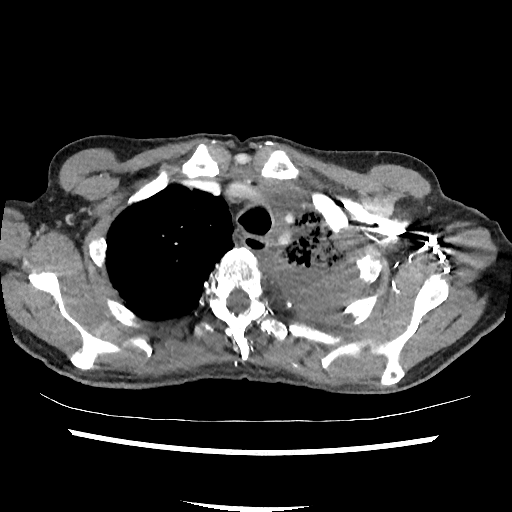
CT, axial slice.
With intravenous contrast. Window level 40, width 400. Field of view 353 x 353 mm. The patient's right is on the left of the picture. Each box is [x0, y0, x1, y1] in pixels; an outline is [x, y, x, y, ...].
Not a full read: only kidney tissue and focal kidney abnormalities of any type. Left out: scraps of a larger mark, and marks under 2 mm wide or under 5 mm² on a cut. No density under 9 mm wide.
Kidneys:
This slice is roughly 20 cm above the level of the kidneys and shows no kidney.